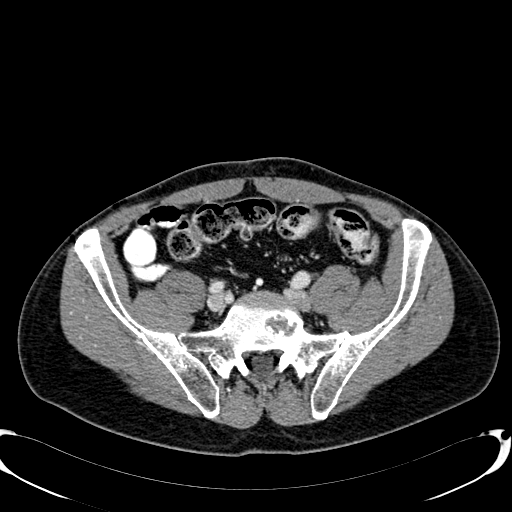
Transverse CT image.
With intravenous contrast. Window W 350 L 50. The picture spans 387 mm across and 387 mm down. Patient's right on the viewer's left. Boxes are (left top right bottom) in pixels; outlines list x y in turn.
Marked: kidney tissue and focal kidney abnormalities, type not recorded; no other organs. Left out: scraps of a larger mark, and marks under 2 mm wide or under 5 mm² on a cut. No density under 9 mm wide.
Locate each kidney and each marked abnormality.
No kidney is on this slice, which lies roughly 12 cm below the level of the kidney.